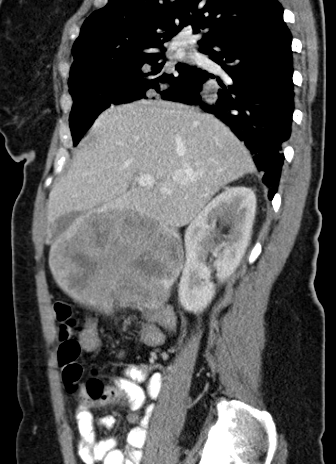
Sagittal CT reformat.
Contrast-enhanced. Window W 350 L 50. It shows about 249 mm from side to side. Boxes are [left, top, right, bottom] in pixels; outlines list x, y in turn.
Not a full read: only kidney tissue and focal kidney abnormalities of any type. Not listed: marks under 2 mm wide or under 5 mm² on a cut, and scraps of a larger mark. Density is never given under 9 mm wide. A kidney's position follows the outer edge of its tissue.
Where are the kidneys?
The right renal parenchyma is at [177, 183, 258, 315].
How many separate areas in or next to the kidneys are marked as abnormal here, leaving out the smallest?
None to list on this cut.